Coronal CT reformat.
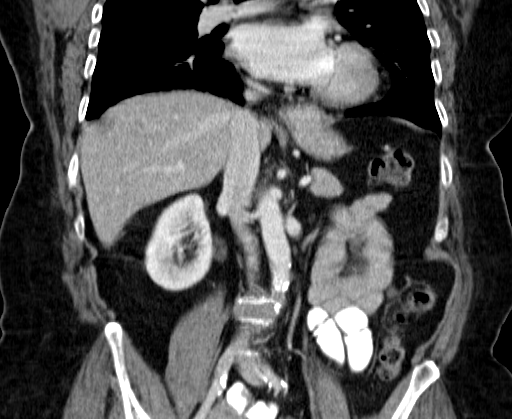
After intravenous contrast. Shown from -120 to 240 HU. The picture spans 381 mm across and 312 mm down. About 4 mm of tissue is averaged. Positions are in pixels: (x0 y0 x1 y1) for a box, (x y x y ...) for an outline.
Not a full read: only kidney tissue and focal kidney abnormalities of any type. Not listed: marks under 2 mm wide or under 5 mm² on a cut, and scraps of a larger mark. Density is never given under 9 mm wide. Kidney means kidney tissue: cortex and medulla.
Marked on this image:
Right kidney (143 194 215 293). The left kidney is not seen on this cut.
The right kidney shows no marked focal abnormality here.